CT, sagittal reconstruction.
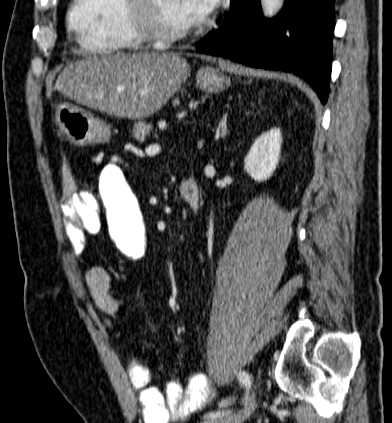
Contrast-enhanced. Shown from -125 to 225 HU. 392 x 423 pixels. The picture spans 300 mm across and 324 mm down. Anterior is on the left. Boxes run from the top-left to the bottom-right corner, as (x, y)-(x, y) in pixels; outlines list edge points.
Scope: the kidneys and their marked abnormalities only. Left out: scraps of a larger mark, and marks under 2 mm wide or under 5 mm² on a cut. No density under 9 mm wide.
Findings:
Left kidney tissue: (242, 125)-(284, 184).
No focal lesion is recorded in the left kidney on this cut.